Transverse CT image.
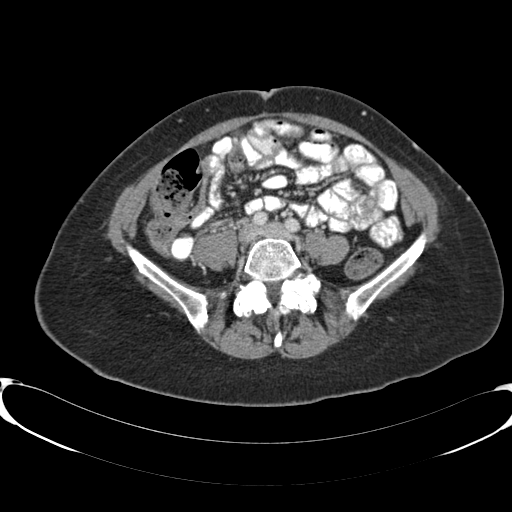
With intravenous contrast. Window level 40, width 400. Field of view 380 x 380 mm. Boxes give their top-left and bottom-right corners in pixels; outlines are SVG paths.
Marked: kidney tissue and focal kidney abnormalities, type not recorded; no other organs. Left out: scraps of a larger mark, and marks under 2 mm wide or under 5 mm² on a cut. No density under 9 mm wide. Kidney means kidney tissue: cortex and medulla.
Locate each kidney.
No kidney is on this slice, which lies roughly 4 cm below the level of the kidneys.
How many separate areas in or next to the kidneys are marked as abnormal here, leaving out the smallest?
None.